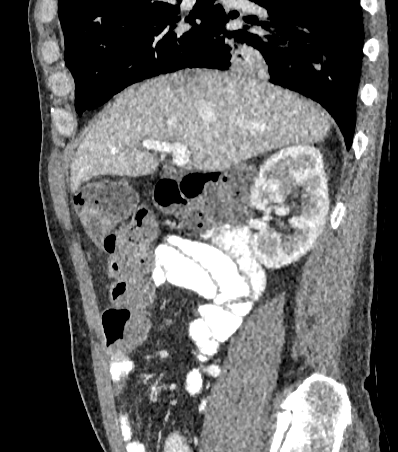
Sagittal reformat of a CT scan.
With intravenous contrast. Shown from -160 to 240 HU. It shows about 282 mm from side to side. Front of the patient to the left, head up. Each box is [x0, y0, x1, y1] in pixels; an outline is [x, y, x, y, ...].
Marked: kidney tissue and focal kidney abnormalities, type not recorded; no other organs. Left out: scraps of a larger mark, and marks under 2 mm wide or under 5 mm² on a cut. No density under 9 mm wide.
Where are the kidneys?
Right kidney [249, 142, 332, 272].
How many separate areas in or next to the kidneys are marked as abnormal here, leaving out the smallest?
One.
- Right renal focal lesion, at [278, 217, 297, 230]; seen only at its margin on this cut.